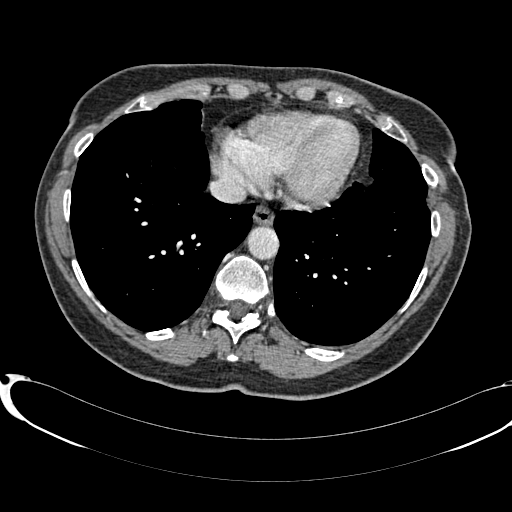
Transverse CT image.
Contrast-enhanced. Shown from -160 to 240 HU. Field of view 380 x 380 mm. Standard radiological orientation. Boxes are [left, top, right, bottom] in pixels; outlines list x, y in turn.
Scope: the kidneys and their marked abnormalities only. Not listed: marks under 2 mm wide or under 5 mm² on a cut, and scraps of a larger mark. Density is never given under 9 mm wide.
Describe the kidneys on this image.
No kidney is on this slice, which lies about 8 cm above the level of the kidneys.